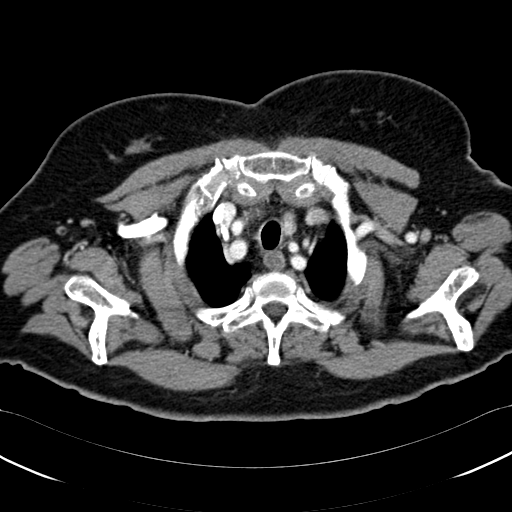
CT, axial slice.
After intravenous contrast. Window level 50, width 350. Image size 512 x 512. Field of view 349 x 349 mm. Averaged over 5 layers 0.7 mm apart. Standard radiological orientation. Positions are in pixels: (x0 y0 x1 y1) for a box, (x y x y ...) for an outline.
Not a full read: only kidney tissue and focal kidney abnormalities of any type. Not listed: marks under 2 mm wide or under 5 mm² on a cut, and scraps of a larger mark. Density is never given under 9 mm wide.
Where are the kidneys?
No kidney is on this slice, which lies roughly 20 cm above the level of the kidneys.
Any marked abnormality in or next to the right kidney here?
No.
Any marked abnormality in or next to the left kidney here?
No.